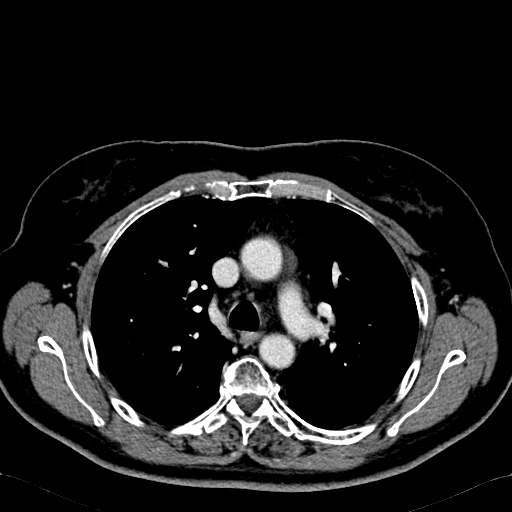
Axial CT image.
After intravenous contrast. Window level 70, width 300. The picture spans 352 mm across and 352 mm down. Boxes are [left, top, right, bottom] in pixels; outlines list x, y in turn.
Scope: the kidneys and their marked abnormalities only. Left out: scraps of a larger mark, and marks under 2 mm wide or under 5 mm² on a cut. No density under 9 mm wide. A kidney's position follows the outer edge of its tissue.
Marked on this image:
No kidney is on this slice, which lies about 18 cm above the level of the kidney.